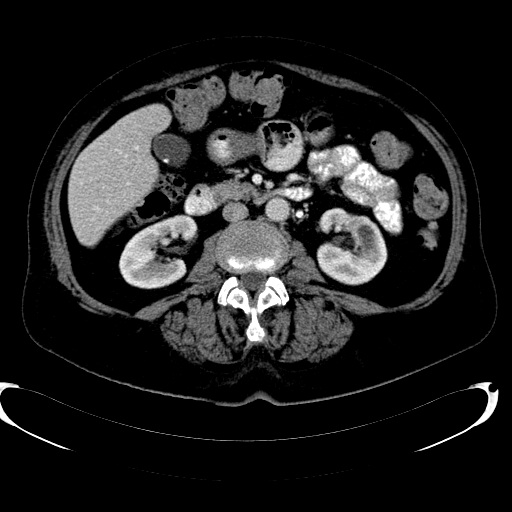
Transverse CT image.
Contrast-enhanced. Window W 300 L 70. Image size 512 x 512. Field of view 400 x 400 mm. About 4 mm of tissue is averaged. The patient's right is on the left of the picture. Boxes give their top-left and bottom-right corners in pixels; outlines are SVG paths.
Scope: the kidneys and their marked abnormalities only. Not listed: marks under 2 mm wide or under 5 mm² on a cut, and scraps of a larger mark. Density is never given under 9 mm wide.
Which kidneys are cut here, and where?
Right kidney tissue: x1=117 y1=213 x2=199 y2=290, cut through its middle third. Left kidney tissue: x1=315 y1=206 x2=389 y2=287, cut through its middle third.
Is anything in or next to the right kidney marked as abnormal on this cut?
No. The right kidney shows no marked lesion here.
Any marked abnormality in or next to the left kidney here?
Yes. The left kidney has a lesion of 7 by 7 mm, at x1=346 y1=236 x2=357 y2=247. The left kidney has a lesion of 20 by 12 mm, anterolateral part, at x1=356 y1=225 x2=376 y2=252; mean about 25 HU, hypodense to the adjacent parenchyma (105 HU).